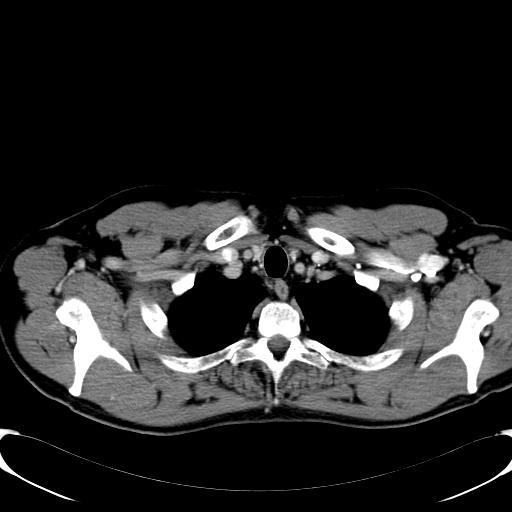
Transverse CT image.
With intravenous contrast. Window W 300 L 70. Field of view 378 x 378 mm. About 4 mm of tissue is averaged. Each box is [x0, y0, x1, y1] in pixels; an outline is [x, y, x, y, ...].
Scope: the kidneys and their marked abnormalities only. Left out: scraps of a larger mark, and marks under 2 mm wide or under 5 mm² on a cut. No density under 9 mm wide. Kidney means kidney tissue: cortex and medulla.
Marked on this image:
No kidney is on this slice, which lies roughly 27 cm above the level of the kidney.